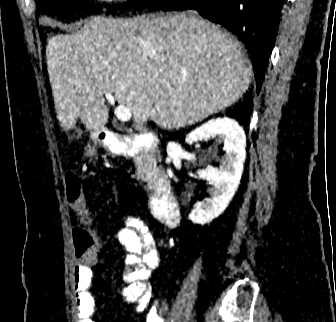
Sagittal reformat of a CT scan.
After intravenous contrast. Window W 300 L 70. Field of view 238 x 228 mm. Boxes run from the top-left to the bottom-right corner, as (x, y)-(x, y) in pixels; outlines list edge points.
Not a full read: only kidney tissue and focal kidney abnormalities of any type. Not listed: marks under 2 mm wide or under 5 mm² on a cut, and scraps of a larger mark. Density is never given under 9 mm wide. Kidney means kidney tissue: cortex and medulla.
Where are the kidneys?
Right kidney (185, 115)-(248, 225).
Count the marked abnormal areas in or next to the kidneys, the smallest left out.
None.
No abnormality is recorded in the right kidney on this cut.